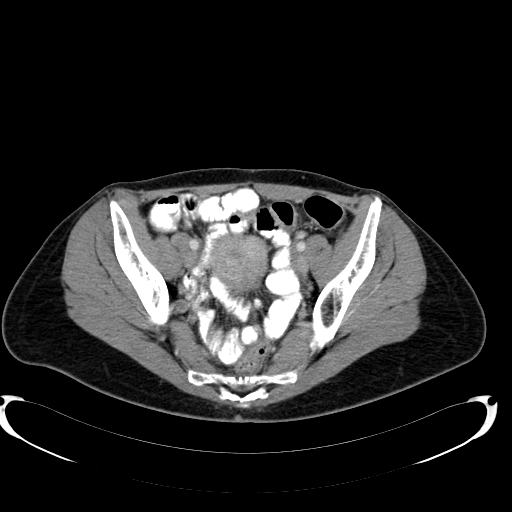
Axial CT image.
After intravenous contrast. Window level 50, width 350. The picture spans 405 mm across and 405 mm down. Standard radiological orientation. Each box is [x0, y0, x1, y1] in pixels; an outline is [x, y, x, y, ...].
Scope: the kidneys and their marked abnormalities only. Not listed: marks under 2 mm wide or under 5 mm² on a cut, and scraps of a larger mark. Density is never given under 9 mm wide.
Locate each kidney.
This slice is roughly 12 cm below the level of the kidney and shows no kidney.
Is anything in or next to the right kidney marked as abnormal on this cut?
No.
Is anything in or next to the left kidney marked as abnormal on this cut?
No.